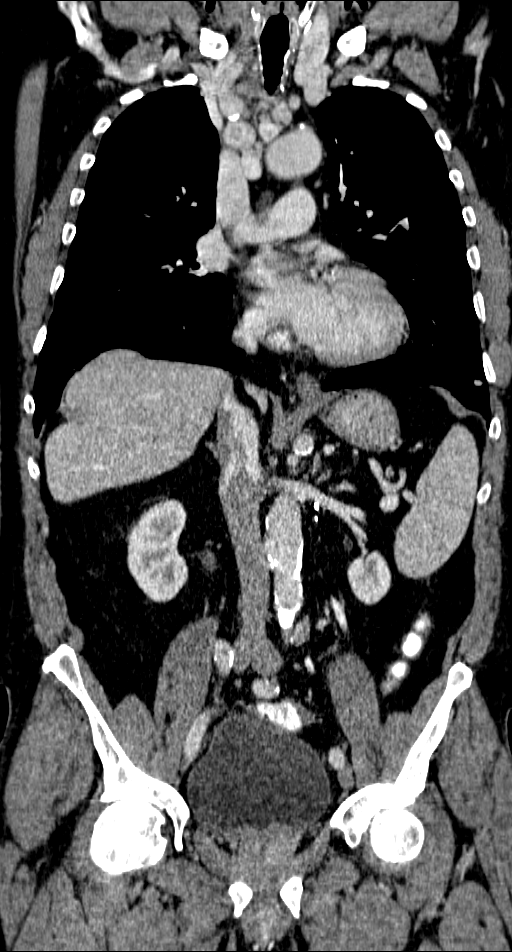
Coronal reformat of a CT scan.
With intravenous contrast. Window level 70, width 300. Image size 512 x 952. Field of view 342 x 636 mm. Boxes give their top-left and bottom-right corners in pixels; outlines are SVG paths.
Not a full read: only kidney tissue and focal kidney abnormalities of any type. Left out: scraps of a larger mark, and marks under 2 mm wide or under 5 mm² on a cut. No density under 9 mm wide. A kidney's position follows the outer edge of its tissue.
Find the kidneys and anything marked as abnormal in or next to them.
The right renal parenchyma is at x1=127 y1=499 x2=189 y2=606. The left renal parenchyma is at x1=345 y1=550 x2=393 y2=606.
No abnormality is recorded in either kidney on this cut.